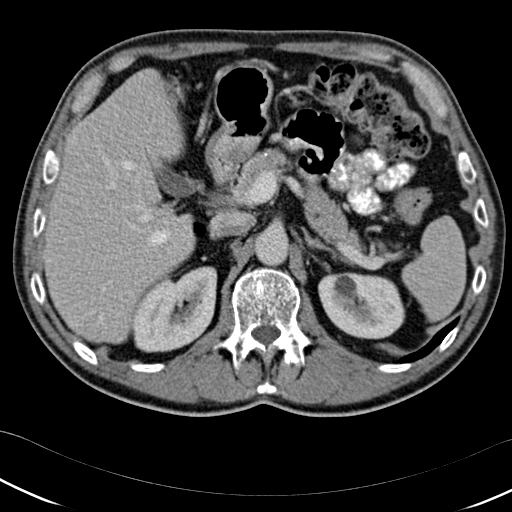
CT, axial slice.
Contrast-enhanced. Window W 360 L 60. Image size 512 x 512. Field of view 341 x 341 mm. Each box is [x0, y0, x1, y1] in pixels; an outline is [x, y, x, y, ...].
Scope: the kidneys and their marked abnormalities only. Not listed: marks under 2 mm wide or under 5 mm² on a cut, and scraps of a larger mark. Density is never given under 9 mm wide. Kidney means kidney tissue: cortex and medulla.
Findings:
The right renal parenchyma is at [132, 265, 219, 355]. Left kidney tissue: outline [346, 274, 358, 274, 385, 278, 396, 287, 399, 293, 400, 300, 402, 302, 404, 317, 400, 327, 395, 332, 387, 336, 386, 338, 361, 338, 344, 332, 330, 320, 326, 310, 324, 309, 323, 304, 321, 303, 318, 294, 318, 285, 325, 277, 330, 275, 341, 275, 336, 284, 337, 288, 344, 295, 352, 295, 355, 292, 355, 285, 353, 281], cut through its upper third.
1.4 x 1.2 cm abnormality of the left kidney, anteromedial part, at [335, 275, 356, 296]; mean about 5 HU, near water density.
No focal abnormality is marked in the right kidney on this image.